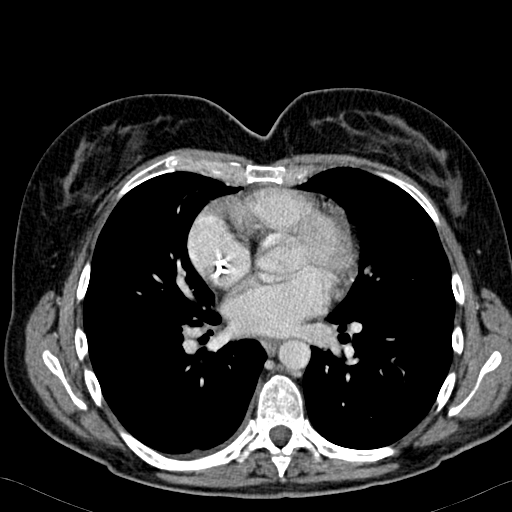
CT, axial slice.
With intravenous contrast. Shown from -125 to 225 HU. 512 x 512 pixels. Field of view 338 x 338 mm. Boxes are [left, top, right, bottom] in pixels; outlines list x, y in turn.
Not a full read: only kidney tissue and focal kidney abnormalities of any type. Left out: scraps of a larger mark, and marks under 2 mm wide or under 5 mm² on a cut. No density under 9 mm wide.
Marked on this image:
The slice lies above the level of the kidneys, by about 9 cm; no kidney tissue is cut.